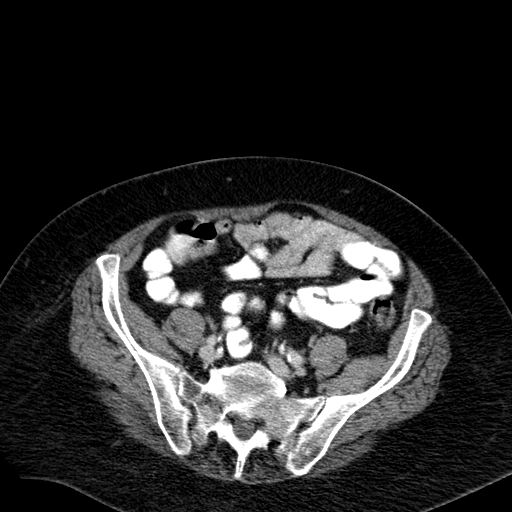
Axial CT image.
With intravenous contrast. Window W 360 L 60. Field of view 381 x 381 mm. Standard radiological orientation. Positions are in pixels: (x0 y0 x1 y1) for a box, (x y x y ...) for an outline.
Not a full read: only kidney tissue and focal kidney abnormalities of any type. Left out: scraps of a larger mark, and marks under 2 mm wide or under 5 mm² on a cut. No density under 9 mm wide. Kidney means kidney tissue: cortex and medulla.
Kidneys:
The slice lies below the level of the kidneys, by about 7 cm; no kidney tissue is cut.